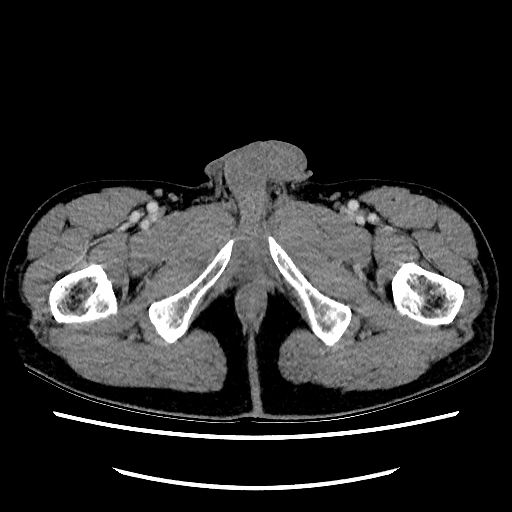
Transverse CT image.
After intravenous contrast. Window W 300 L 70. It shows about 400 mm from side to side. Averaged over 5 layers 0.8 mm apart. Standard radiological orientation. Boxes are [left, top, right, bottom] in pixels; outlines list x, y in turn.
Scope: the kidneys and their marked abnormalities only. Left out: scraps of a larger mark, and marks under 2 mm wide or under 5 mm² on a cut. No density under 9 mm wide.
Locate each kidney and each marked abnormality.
No kidney is on this slice, which lies roughly 25 cm below the level of the kidneys.